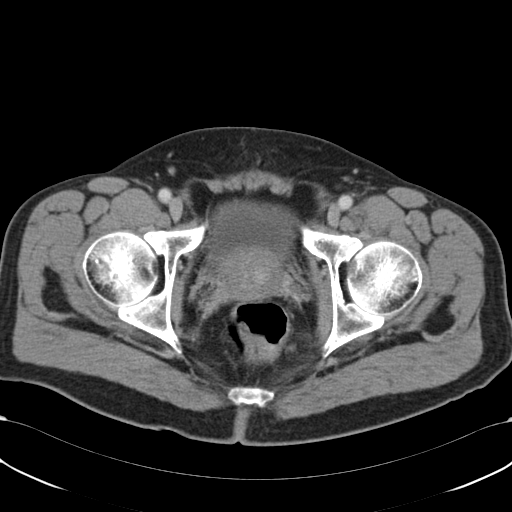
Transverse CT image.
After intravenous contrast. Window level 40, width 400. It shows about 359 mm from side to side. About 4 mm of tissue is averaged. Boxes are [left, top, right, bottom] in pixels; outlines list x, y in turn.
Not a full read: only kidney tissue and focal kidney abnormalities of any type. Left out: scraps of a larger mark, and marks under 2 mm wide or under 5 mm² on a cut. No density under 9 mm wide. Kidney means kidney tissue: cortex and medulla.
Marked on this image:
No kidney is on this slice, which lies about 15 cm below the level of the kidneys.